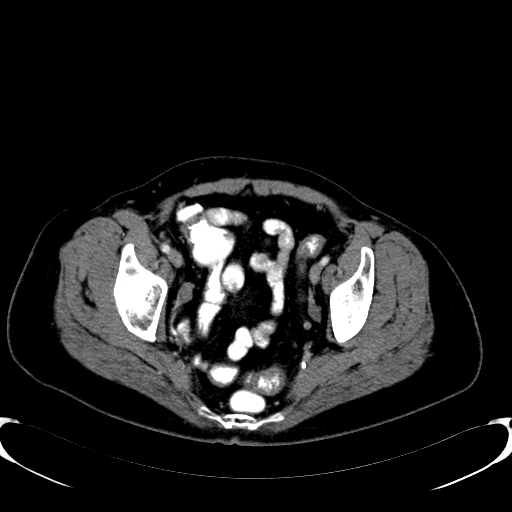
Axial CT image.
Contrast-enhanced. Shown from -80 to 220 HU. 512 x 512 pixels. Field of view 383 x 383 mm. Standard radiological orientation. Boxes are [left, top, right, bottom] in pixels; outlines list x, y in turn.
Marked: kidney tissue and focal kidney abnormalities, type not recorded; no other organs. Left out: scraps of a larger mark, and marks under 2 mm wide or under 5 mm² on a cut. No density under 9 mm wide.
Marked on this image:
The slice lies below the level of the kidneys, by about 12 cm; no kidney tissue is cut.